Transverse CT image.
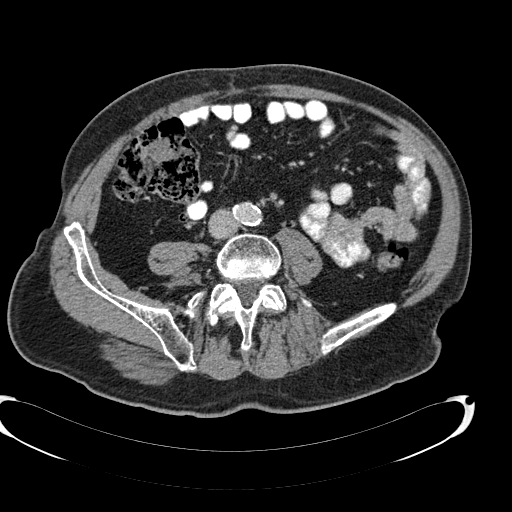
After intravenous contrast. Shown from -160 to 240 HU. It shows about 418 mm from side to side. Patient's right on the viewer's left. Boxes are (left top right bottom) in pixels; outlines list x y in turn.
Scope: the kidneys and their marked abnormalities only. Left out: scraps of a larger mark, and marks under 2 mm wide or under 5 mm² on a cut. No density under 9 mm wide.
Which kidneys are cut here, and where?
No kidney is on this slice, which lies about 3 cm below the level of the kidneys.
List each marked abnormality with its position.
None.